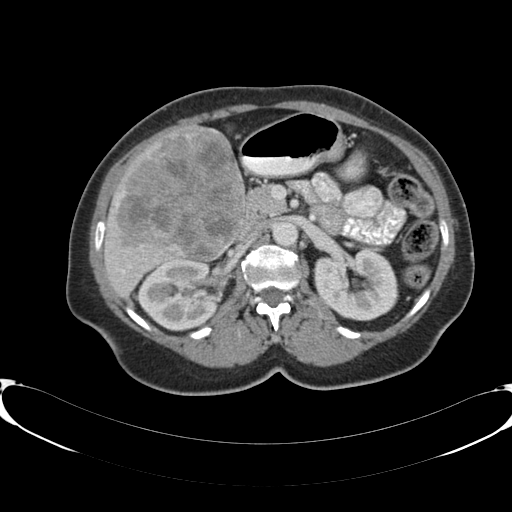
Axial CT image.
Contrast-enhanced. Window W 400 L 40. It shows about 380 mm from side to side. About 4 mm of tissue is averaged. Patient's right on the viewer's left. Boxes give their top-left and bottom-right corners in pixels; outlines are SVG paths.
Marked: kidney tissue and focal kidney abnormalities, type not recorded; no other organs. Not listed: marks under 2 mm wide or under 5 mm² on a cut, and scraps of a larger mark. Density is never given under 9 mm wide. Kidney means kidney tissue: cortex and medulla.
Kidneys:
The right renal parenchyma is at x1=136 y1=258 x2=224 y2=333, cut through its middle third. Left kidney tissue: x1=312 y1=247 x2=399 y2=323.
The left kidney shows no marked focal abnormality here.